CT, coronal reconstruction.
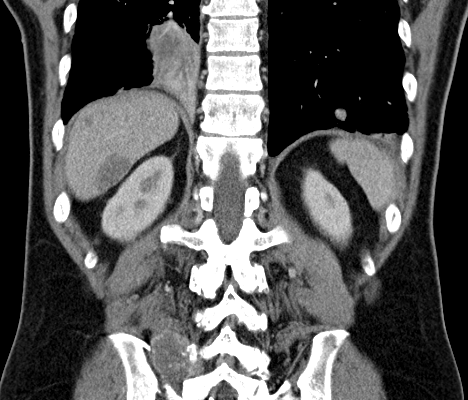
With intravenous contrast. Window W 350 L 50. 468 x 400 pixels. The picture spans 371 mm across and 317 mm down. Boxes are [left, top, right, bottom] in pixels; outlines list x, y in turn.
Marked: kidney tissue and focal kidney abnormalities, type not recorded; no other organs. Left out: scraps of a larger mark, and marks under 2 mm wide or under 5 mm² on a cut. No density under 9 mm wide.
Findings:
Right kidney [99, 154, 175, 243]. Left kidney [302, 168, 354, 245].
No focal abnormality is marked in either kidney on this image.